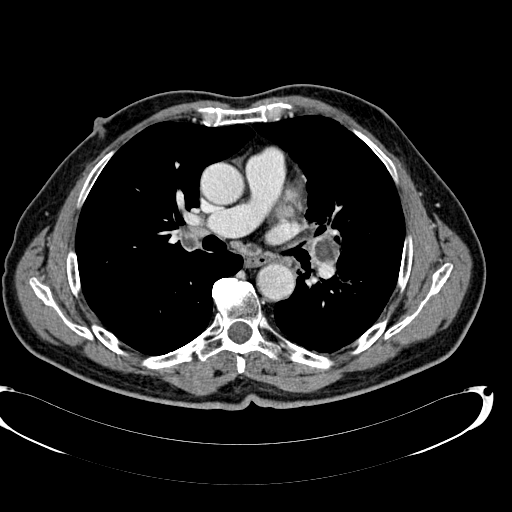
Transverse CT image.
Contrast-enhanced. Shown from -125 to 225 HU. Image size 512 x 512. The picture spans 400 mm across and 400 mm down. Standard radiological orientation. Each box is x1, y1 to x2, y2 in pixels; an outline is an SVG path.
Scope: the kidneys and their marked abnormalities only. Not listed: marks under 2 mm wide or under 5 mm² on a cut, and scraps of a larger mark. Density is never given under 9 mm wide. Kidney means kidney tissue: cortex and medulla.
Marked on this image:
The slice lies above the level of the kidney, by roughly 17 cm; no kidney tissue is cut.